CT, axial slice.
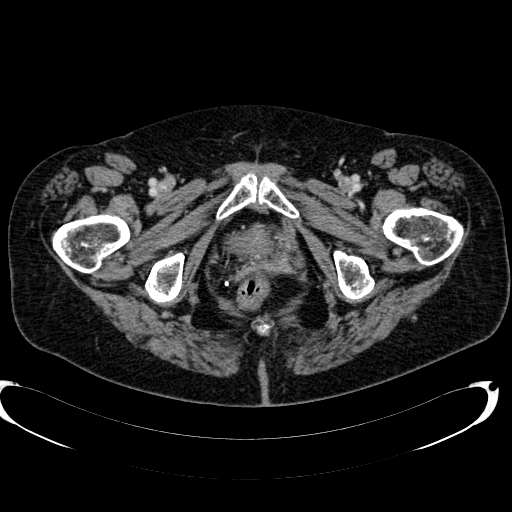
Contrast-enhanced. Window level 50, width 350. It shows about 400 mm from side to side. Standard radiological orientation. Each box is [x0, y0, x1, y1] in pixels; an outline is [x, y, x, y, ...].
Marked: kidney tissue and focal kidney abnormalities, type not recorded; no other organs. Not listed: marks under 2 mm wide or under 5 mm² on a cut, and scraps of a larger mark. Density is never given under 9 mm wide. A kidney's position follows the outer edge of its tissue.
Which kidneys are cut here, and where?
No kidney is on this slice, which lies about 16 cm below the level of the kidneys.
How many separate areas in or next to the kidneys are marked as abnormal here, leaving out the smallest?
None.